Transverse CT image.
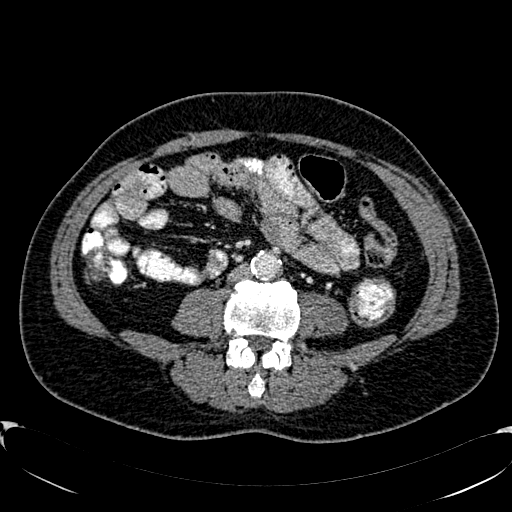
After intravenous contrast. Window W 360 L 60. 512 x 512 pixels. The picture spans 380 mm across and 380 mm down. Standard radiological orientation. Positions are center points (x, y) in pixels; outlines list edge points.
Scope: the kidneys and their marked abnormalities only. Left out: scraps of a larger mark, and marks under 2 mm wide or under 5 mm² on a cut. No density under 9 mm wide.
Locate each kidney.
No kidney is on this slice, which lies less than 3 cm below the level of the kidney.
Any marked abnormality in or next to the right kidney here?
No.
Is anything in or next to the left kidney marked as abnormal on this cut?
No.